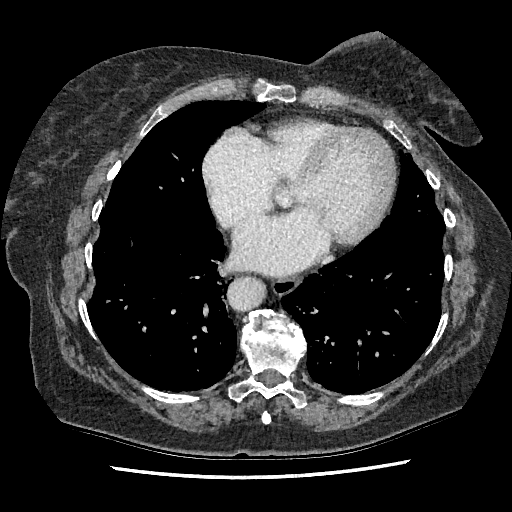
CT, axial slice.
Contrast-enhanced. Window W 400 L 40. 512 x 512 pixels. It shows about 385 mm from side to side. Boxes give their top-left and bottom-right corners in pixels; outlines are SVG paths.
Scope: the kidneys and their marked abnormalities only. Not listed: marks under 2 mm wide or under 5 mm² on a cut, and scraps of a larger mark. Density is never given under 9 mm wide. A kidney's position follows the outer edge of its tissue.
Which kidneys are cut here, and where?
The slice lies above the level of the kidneys, by roughly 3 cm; no kidney tissue is cut.
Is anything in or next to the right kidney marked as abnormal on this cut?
No.
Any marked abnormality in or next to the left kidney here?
No.